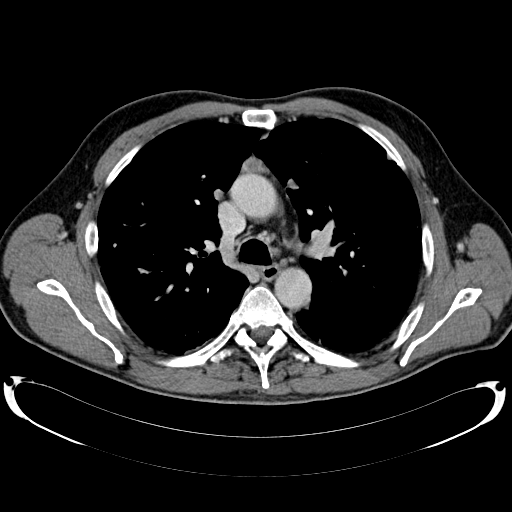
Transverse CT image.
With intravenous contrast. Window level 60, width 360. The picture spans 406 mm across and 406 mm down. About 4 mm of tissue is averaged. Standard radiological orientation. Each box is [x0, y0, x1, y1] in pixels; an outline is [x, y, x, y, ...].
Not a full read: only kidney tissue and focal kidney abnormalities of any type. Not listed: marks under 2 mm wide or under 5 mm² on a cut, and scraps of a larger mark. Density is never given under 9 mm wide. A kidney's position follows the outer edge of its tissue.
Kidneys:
No kidney is on this slice, which lies about 19 cm above the level of the kidneys.